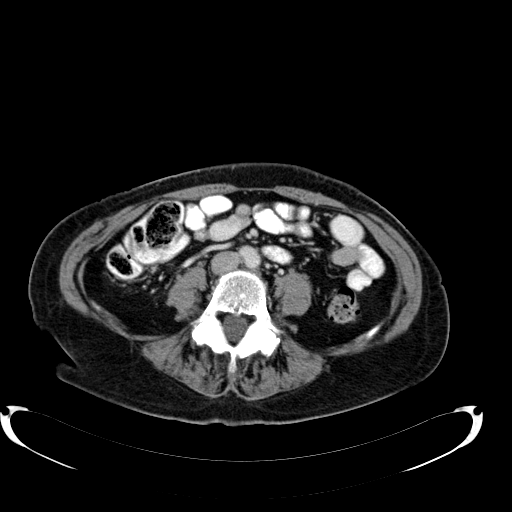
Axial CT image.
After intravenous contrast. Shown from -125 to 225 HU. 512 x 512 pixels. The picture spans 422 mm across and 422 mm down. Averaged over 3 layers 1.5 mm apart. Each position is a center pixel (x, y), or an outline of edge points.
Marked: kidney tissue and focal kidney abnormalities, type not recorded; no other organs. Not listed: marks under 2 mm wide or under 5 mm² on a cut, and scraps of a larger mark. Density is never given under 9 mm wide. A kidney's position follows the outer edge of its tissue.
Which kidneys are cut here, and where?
No kidney is on this slice, which lies roughly 3 cm below the level of the kidneys.
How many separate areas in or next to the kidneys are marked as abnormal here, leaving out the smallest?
None.